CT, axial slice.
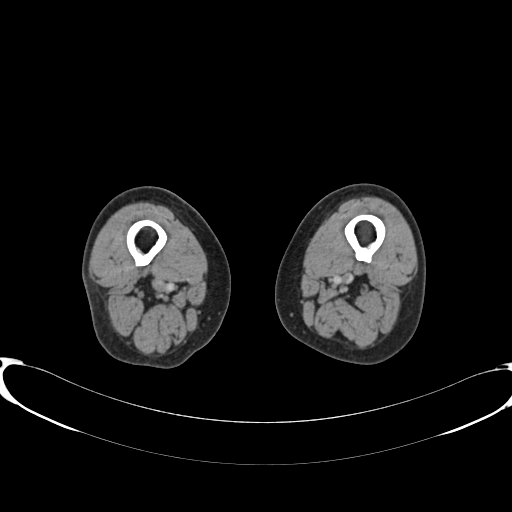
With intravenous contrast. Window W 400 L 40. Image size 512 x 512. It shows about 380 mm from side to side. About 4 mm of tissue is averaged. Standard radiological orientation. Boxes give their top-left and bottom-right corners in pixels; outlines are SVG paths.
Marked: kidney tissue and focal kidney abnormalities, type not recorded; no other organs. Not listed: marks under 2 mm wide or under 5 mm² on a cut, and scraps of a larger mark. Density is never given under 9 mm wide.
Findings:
The slice lies below the level of the kidneys, by roughly 43 cm; no kidney tissue is cut.